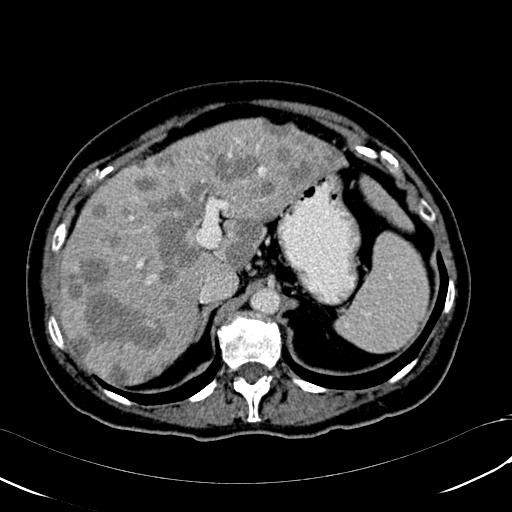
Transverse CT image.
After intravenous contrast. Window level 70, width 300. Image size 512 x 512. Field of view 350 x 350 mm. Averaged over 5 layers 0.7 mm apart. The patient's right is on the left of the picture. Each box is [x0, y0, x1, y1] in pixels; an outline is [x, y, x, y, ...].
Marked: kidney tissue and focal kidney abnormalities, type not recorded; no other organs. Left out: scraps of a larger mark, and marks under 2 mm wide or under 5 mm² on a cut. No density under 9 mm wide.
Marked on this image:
No kidney is on this slice, which lies less than 3 cm above the level of the kidneys.